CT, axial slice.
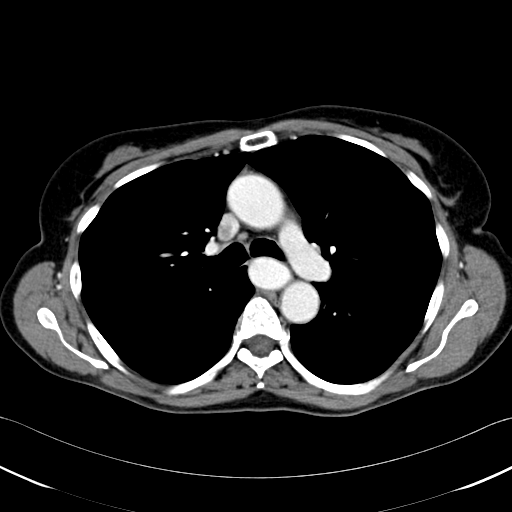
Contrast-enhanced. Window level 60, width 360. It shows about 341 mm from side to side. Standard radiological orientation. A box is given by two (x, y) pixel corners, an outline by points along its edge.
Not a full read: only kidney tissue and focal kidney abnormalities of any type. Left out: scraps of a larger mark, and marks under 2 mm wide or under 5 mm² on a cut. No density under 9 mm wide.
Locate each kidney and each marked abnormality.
The slice lies above the level of the kidneys, by roughly 13 cm; no kidney tissue is cut.